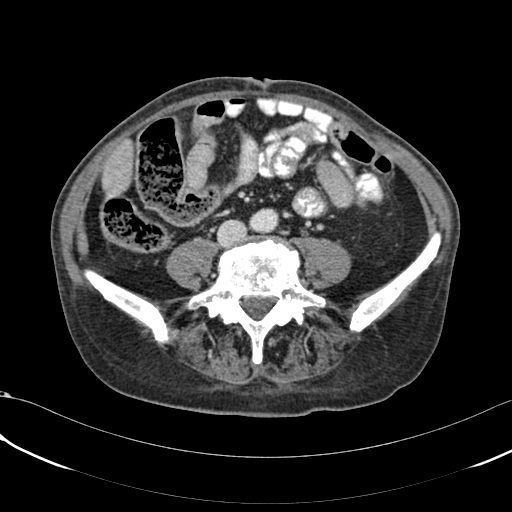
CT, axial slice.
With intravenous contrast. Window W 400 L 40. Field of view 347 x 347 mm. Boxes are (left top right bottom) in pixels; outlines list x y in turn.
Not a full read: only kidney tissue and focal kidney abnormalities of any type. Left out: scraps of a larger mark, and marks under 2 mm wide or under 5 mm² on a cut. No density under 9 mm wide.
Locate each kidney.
No kidney is on this slice, which lies less than 3 cm below the level of the kidneys.
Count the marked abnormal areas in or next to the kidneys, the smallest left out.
None.